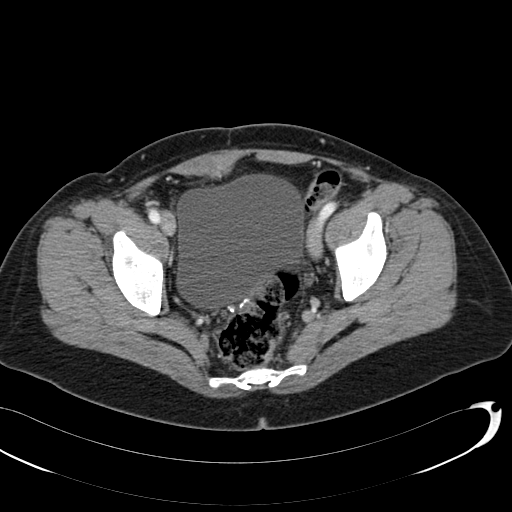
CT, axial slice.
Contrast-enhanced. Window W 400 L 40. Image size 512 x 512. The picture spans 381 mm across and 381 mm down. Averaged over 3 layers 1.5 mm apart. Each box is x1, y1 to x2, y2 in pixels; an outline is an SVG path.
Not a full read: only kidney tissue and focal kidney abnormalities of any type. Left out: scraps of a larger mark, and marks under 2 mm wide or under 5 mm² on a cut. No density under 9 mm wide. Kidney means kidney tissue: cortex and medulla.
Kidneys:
No kidney is on this slice, which lies roughly 11 cm below the level of the kidneys.